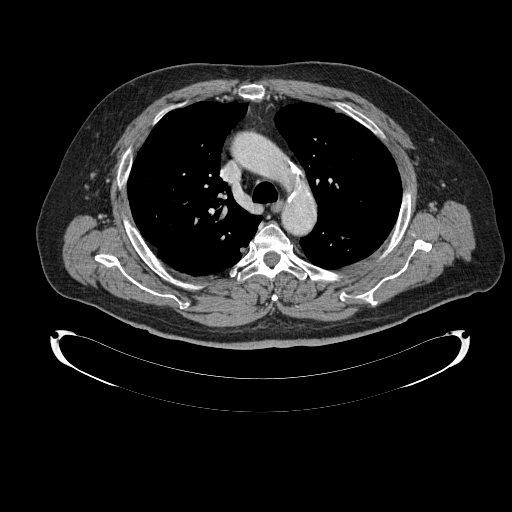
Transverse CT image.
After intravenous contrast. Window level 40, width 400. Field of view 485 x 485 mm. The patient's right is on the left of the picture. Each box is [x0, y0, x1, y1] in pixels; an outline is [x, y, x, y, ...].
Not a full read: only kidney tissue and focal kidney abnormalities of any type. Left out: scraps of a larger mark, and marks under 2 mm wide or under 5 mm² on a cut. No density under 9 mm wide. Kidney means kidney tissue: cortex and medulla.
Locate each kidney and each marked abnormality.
No kidney is on this slice, which lies roughly 19 cm above the level of the kidneys.